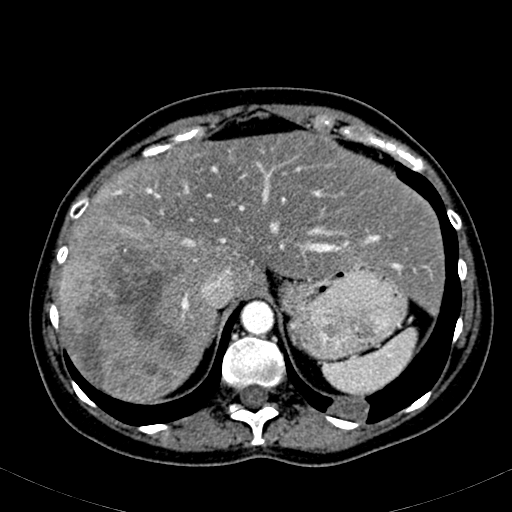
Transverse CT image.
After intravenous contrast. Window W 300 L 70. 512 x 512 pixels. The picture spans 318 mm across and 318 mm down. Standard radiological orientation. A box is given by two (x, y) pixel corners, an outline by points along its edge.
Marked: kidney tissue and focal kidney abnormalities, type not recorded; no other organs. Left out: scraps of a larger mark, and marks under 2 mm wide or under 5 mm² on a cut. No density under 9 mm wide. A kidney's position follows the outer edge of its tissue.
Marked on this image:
No kidney is on this slice, which lies less than 3 cm above the level of the kidneys.